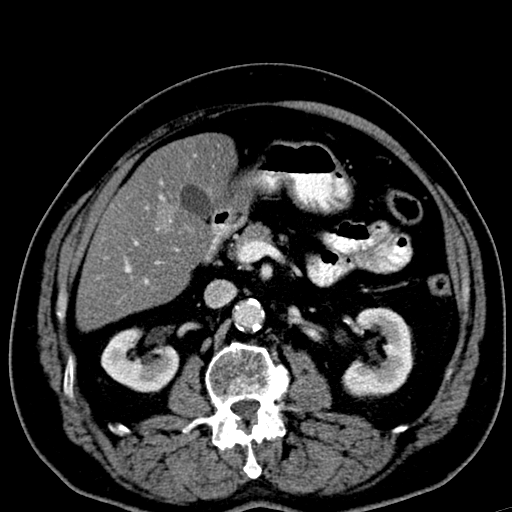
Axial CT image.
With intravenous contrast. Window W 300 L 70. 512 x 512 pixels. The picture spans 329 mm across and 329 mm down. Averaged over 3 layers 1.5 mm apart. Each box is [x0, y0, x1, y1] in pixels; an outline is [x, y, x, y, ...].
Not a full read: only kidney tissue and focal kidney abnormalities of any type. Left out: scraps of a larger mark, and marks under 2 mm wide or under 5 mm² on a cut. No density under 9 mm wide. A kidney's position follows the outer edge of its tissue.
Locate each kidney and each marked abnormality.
The right renal parenchyma is at [99, 327, 181, 394]. Left kidney tissue: [341, 306, 413, 398].
No focal abnormality is marked in either kidney on this image.